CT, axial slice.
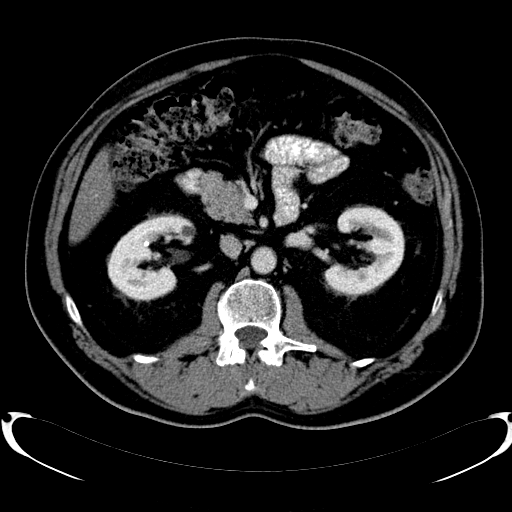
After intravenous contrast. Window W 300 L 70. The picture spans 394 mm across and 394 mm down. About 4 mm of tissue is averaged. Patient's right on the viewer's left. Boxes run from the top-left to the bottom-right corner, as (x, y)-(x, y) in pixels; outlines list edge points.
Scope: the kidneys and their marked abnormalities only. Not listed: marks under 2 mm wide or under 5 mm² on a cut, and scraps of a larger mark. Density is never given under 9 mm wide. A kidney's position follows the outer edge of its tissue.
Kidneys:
Right kidney tissue: outline (162, 215) (173, 215) (182, 217) (187, 219) (191, 225) (185, 225) (181, 228) (181, 234) (183, 238) (177, 233) (173, 233) (167, 237) (162, 237) (152, 243) (149, 247) (152, 250) (149, 260) (140, 263) (138, 266) (140, 269) (155, 270) (166, 265) (176, 276) (177, 285) (172, 291) (154, 299) (148, 301) (134, 300) (114, 285) (108, 275) (108, 260) (116, 243) (122, 236) (136, 225) (147, 222); the slice crosses its interpolar region. Left kidney (324, 206)-(407, 297), at the level of its interpolar region.
The right kidney has an abnormality of 11 x 10 mm, anteromedial part, at (180, 224)-(196, 239); attenuation near 20 HU, lower than the kidney tissue beside it (about 145 HU).
No focal abnormality is marked in the left kidney on this image.